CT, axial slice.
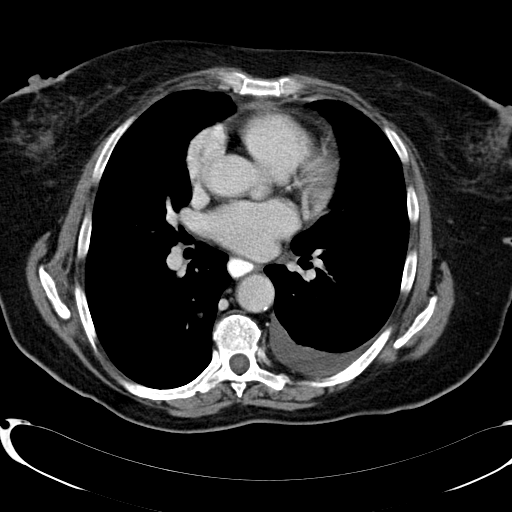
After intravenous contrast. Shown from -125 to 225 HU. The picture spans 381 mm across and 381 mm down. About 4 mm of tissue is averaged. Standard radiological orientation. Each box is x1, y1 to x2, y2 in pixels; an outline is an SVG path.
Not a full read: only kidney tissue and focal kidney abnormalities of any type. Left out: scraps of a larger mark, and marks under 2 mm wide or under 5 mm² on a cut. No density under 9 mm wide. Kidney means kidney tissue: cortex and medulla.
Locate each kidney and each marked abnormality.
No kidney is on this slice, which lies roughly 11 cm above the level of the kidneys.